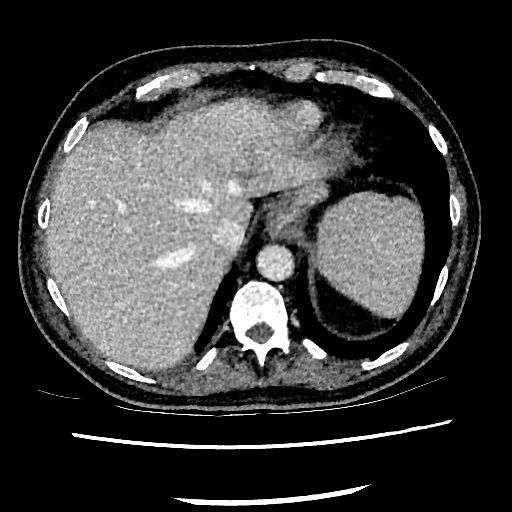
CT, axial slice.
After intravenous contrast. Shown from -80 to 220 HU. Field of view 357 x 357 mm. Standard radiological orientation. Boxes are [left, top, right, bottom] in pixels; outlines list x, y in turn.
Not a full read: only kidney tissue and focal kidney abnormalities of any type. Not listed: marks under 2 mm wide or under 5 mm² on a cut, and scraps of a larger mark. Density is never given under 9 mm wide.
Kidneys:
The slice lies above the level of the kidneys, by about 3 cm; no kidney tissue is cut.